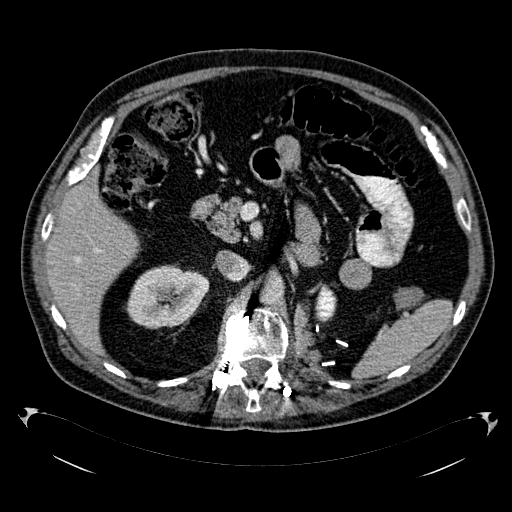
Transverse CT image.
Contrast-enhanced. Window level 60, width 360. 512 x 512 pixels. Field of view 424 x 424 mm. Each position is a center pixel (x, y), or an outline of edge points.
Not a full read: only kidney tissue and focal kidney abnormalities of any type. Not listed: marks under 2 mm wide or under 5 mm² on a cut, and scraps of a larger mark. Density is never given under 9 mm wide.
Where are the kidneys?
Right kidney tissue: outline (160, 266) (173, 266) (184, 272) (198, 273) (206, 278) (209, 283) (209, 289) (196, 312) (185, 323) (178, 326) (145, 326) (135, 321) (132, 317) (129, 317) (131, 312) (128, 302) (136, 281) (144, 273), at the level of its upper third. The left renal fossa holds no kidney.
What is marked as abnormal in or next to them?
No focal abnormality is recorded in the right kidney on this cut.